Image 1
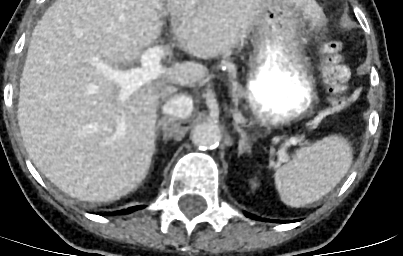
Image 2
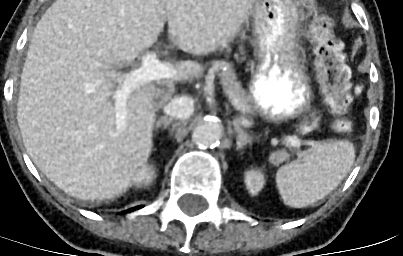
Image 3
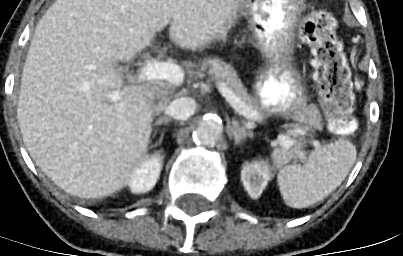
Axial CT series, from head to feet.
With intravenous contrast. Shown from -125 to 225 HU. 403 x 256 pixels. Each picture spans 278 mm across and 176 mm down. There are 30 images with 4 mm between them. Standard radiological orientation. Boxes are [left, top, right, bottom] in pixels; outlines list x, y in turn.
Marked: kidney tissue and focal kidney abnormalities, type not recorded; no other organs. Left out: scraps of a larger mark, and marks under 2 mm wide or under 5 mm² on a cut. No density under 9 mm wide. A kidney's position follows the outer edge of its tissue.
The left kidney comes into view on image 2. Right kidney: first seen on image 2. Image 2: right kidney [135, 165, 157, 189] and left kidney [244, 167, 266, 196]. No abnormality is marked on images 1 to 3.
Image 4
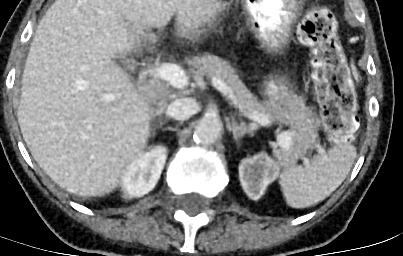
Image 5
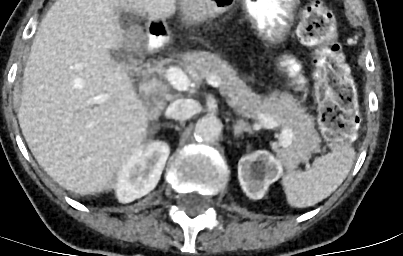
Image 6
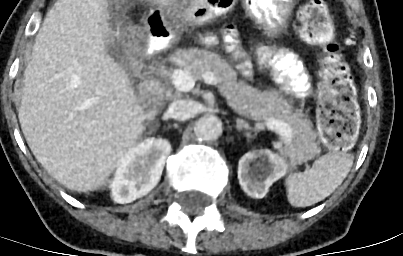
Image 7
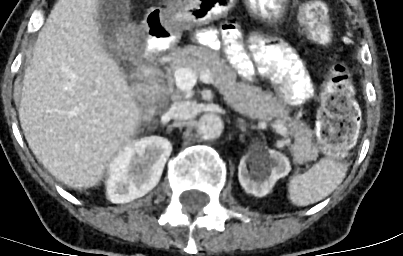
On image 6, right kidney [110, 137, 172, 206] and left kidney [236, 148, 289, 201]. No abnormality is marked on images 4 to 7.
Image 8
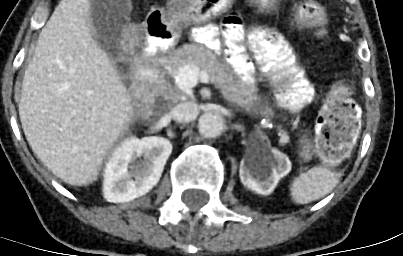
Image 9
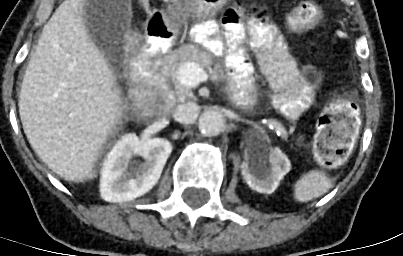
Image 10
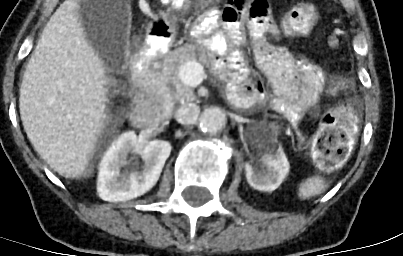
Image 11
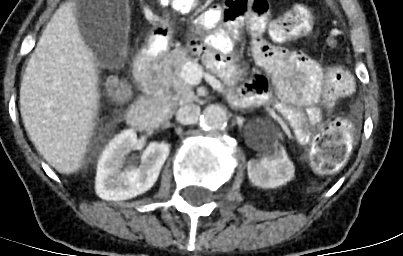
On image 10, right kidney [96, 130, 173, 204] and left kidney [243, 145, 292, 193]. Images 8 to 11: no abnormality recorded.
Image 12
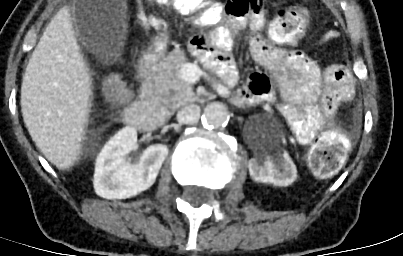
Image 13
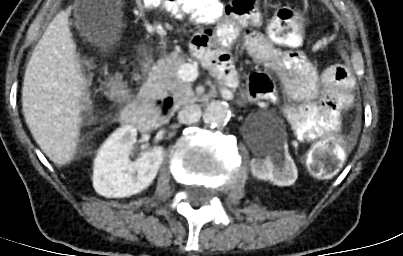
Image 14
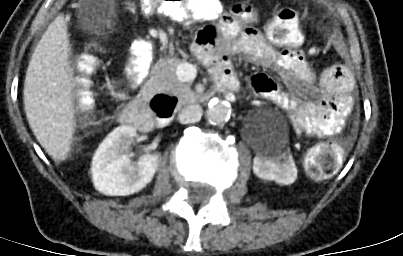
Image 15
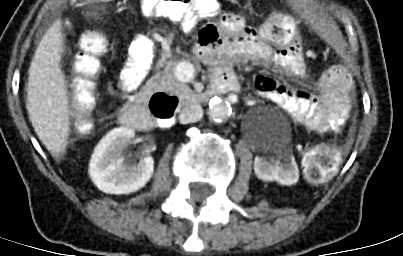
On image 13, right kidney [91, 123, 166, 200] and left kidney [250, 144, 300, 188]. No abnormality is marked on images 12 to 15.
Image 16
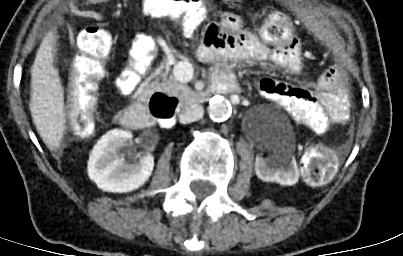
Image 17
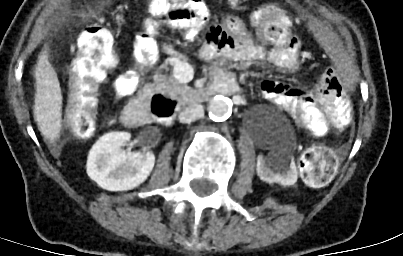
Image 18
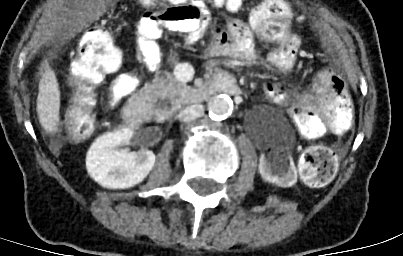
On image 18, right kidney [85, 123, 157, 191] and left kidney [258, 152, 299, 188]. No abnormality is marked on images 16 to 18.
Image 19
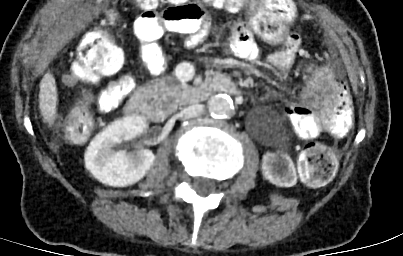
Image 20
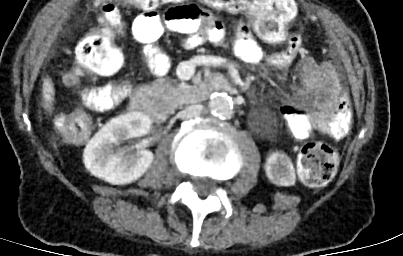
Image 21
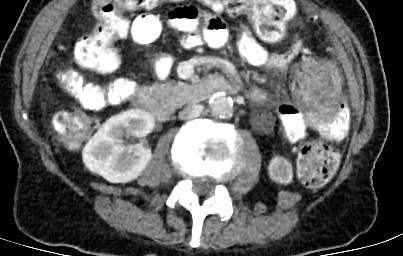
Image 21: right kidney [80, 109, 156, 184] and left kidney [267, 156, 293, 185]. No abnormality is marked on images 19 to 21.
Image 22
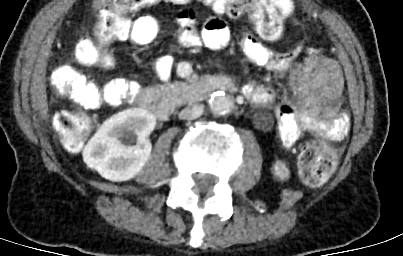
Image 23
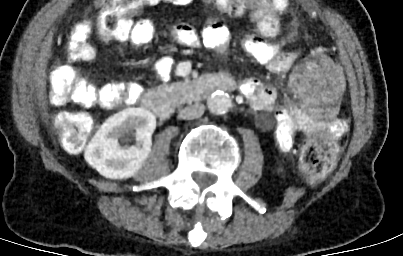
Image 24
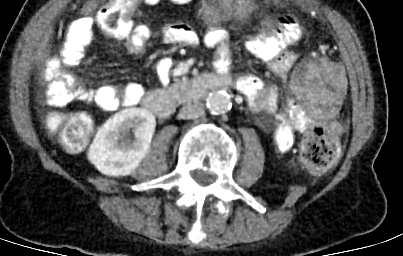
Image 22: right kidney [80, 107, 158, 182] and left kidney [272, 159, 291, 181]. No abnormality is marked on images 22 to 24. Left kidney: last seen on image 22.
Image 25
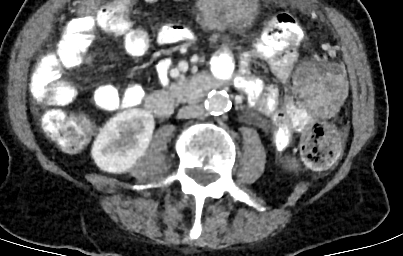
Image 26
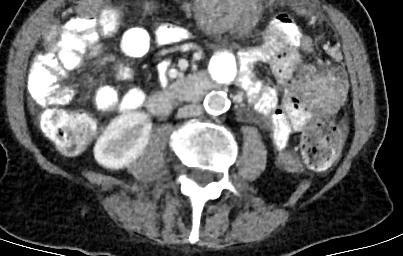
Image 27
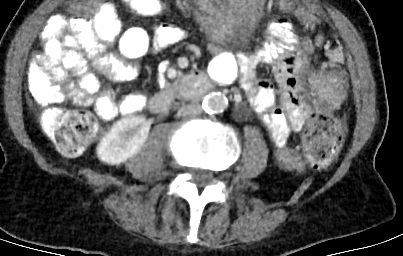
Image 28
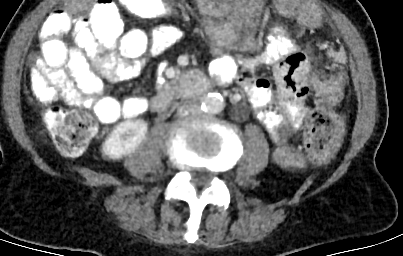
Image 27: right kidney [97, 115, 150, 166]. No abnormality is marked on images 25 to 28.
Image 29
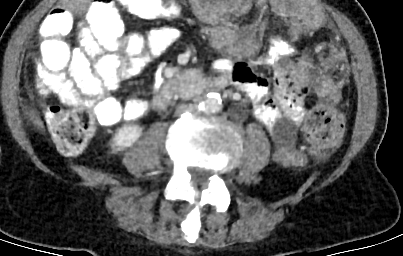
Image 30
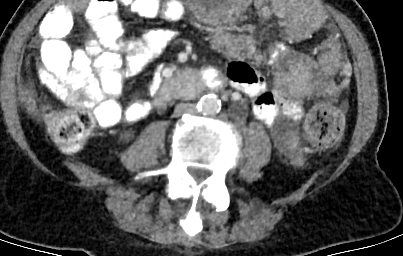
No abnormality is marked on images 29 to 30. Right kidney: last seen on image 29.
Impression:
Right kidney: about 12 cm long, about 130 mL of kidney tissue, no marked abnormalities.
Left kidney: about 9 cm long, about 30 mL of kidney tissue, no marked abnormalities.